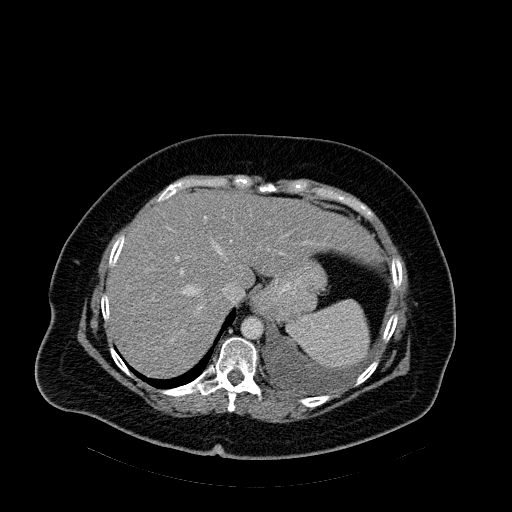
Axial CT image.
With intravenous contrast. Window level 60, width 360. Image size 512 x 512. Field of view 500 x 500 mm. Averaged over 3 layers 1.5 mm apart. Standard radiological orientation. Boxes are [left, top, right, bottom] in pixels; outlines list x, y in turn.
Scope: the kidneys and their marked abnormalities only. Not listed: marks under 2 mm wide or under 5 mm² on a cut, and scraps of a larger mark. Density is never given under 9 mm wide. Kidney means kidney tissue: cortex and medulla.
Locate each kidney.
The slice lies above the level of the kidneys, by about 4 cm; no kidney tissue is cut.
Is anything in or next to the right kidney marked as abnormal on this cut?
No.
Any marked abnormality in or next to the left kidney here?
No.